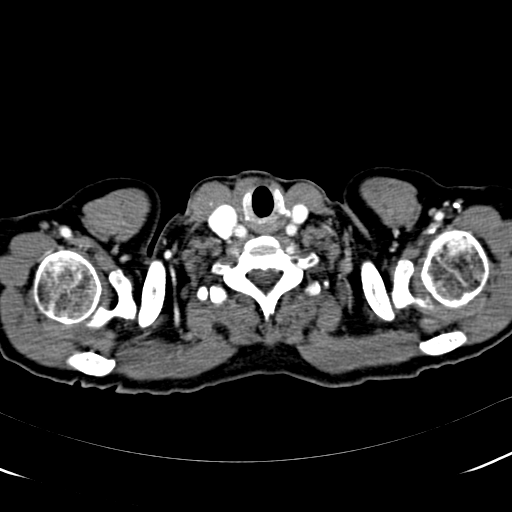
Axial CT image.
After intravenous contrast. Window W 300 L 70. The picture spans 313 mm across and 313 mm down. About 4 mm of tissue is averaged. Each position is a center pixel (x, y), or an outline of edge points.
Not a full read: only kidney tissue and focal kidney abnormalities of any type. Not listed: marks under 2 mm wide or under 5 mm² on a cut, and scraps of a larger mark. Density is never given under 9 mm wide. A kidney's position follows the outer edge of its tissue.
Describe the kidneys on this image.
The slice lies above the level of the kidneys, by about 24 cm; no kidney tissue is cut.